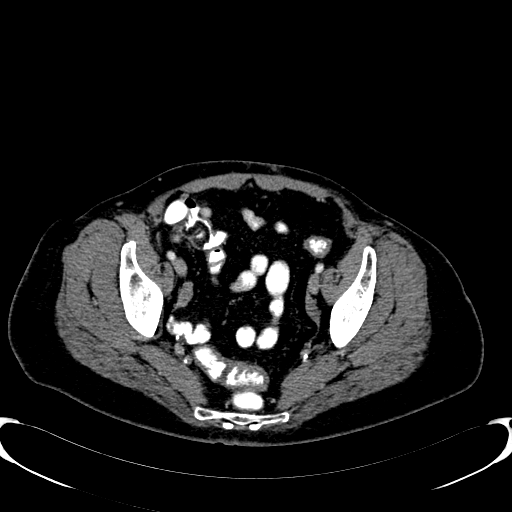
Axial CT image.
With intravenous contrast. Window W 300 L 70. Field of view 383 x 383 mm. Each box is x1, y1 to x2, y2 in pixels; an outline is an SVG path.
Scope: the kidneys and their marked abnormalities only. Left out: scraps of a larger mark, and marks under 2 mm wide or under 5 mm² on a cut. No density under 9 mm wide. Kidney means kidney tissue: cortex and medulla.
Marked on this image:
The slice lies below the level of the kidneys, by about 12 cm; no kidney tissue is cut.